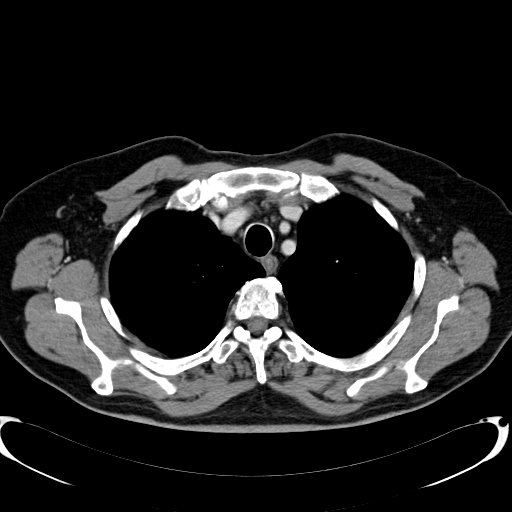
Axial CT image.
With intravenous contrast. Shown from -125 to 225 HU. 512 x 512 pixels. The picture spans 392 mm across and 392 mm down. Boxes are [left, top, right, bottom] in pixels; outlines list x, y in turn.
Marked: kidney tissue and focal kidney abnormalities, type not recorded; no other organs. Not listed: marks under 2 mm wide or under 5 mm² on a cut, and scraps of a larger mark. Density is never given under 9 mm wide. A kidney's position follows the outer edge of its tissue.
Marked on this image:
This slice is about 23 cm above the level of the kidneys and shows no kidney.